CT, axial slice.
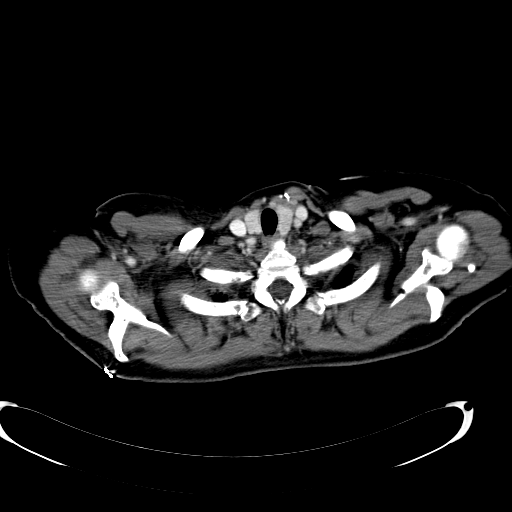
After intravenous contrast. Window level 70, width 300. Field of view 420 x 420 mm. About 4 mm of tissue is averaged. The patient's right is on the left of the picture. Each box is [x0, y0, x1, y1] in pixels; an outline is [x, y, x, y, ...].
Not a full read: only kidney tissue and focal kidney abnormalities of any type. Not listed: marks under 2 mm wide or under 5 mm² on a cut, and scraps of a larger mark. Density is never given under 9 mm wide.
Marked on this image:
The slice lies above the level of the kidneys, by about 24 cm; no kidney tissue is cut.